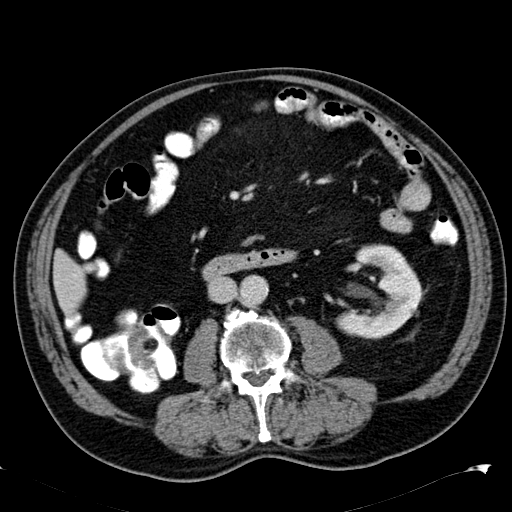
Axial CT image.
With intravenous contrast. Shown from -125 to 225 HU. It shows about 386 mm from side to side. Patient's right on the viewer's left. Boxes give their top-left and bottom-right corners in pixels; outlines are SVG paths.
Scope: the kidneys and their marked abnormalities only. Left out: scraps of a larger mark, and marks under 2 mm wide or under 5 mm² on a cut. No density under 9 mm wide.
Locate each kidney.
There is no right kidney. Left kidney tissue: outline M371 245H386L387 247L394 248L396 251L401 253L403 258L409 264L411 270L415 273L416 278L418 279L420 284V288L422 289V298L420 299L418 308L415 310L412 309L410 311L412 316L409 320L401 328L396 330L389 336L381 338H365L355 336L354 334L346 333L337 325V317L340 316L342 313L346 312H354L359 316H376L378 313L385 309L386 302L389 300V295L384 290L379 288V283L381 282L383 275L382 270L378 267H375L374 265H367L364 263H359L357 261V253L362 248L370 247Z, at the level of its mid portion.
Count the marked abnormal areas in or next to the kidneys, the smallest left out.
One.
- The left kidney has a lesion of 8 x 5 mm, posterolateral part, at x1=409 y1=308 x2=421 y2=318.